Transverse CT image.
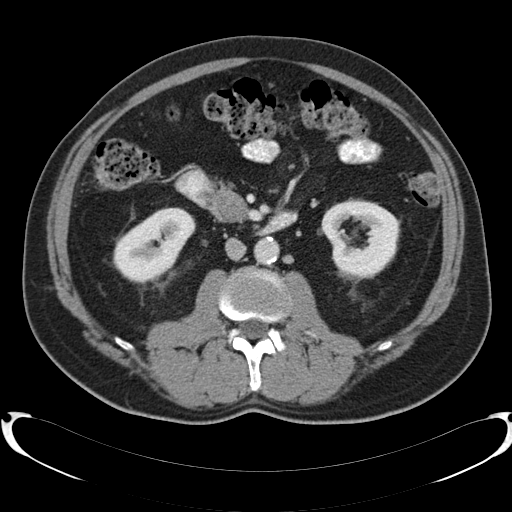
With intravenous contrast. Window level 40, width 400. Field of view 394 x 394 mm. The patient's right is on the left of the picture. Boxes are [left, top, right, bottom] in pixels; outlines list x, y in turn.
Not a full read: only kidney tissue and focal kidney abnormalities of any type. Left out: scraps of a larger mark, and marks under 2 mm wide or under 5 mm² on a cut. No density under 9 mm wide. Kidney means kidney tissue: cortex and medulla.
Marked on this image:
Right kidney tissue: outline [167, 208, 183, 209, 192, 218, 195, 227, 190, 238, 183, 245, 174, 263, 164, 273, 145, 282, 136, 282, 128, 279, 117, 269, 115, 265, 114, 252, 117, 244, 129, 230, 153, 214], at the level of its lower pole. Left kidney tissue: outline [343, 202, 371, 203, 381, 208, 388, 214, 392, 215, 398, 222, 398, 240, 393, 258, 390, 262, 374, 274, 355, 276, 345, 273, 337, 266, 334, 258, 333, 260, 333, 245, 328, 239, 325, 231, 323, 230, 322, 221, 331, 208].
No abnormality is recorded in either kidney on this cut.